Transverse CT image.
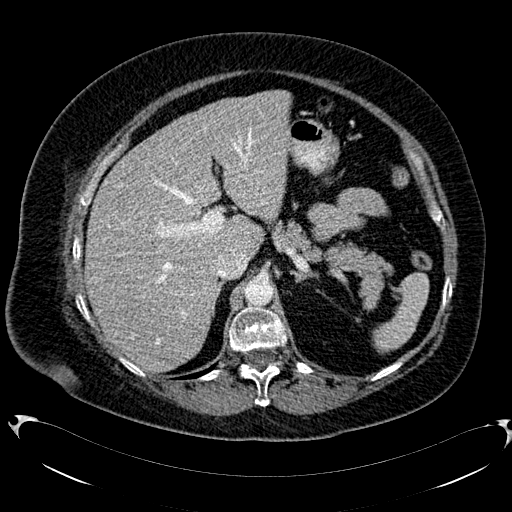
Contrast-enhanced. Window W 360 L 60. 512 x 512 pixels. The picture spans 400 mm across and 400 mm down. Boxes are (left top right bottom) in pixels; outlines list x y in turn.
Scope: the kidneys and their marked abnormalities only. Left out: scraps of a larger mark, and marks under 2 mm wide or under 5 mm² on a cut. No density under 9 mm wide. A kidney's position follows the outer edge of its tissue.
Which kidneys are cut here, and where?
This slice is less than 3 cm above the level of the kidneys and shows no kidney.
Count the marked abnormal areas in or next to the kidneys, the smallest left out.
None.